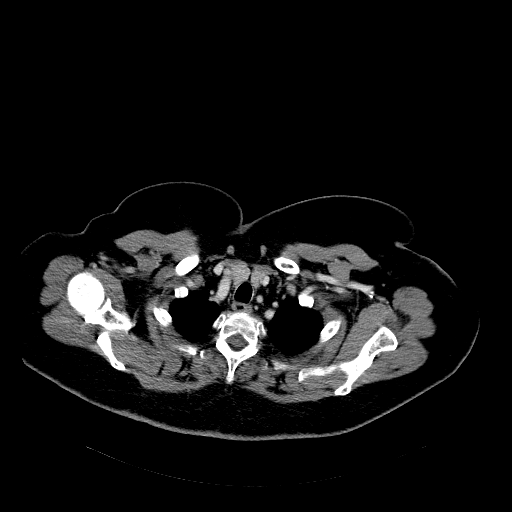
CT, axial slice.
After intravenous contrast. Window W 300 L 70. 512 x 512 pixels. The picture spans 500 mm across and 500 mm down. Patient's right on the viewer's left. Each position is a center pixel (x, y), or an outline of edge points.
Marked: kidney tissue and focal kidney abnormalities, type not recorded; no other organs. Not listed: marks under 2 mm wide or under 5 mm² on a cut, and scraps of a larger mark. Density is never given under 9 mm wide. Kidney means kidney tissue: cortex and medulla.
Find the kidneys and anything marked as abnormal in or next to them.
No kidney is on this slice, which lies about 23 cm above the level of the kidneys.